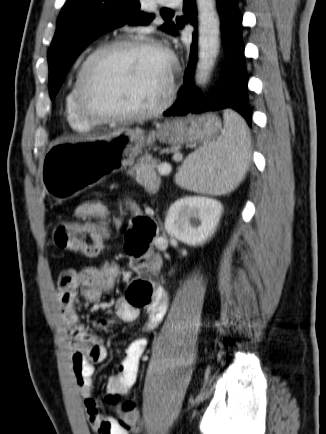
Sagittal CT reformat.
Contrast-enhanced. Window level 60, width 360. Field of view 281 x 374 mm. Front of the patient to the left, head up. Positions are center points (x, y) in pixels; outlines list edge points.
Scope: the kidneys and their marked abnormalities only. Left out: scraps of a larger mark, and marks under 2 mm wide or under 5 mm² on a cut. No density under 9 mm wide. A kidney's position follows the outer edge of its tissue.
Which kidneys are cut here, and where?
Left kidney tissue: outline (180, 197) (209, 197) (221, 202) (223, 208) (222, 216) (216, 231) (207, 242) (202, 245) (186, 245) (177, 239) (174, 239) (170, 235) (167, 235) (165, 231) (167, 212) (174, 201).
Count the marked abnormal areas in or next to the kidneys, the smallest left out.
One.
- The left kidney has a lesion of 11 by 10 mm, at center (195, 222); about 20 HU inside, close to water in density.